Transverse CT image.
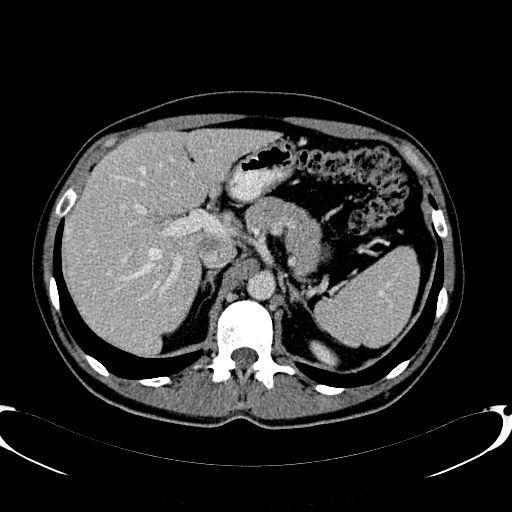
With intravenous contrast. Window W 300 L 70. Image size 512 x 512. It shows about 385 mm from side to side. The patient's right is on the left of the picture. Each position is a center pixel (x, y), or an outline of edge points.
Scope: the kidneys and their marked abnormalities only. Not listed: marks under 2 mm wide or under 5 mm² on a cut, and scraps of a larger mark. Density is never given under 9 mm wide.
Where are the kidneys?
The right kidney is not seen on this cut. Left kidney tissue: outline (311, 340) (318, 340) (326, 345) (334, 353) (337, 363) (333, 365) (328, 365) (318, 359) (313, 354) (311, 350) (310, 347); the slice crosses its upper pole.
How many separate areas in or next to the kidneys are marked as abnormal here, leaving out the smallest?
None.
The left kidney shows no marked focal lesion here.